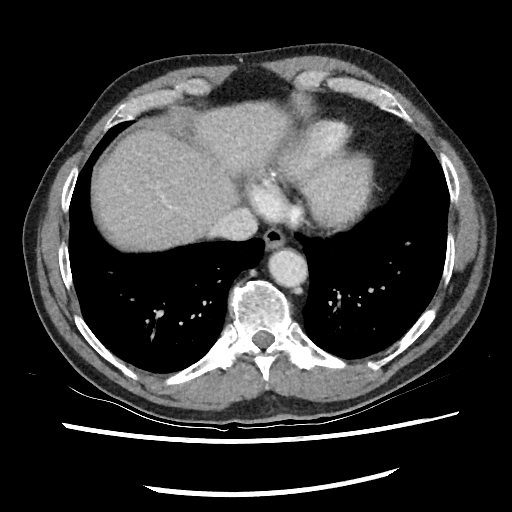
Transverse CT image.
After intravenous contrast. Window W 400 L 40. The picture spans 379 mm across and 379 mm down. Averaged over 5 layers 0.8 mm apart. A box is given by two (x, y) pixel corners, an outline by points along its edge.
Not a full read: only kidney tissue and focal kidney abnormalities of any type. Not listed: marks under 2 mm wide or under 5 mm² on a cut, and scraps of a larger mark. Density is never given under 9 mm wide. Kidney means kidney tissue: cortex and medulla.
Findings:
No kidney is on this slice, which lies roughly 7 cm above the level of the kidneys.